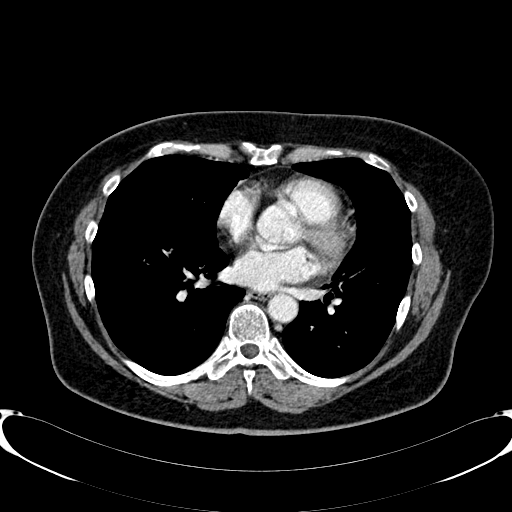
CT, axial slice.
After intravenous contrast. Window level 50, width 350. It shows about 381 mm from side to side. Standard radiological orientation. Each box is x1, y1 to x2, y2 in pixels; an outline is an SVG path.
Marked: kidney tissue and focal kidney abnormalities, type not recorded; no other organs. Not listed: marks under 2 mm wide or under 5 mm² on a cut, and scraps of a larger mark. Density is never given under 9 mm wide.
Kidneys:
No kidney is on this slice, which lies about 12 cm above the level of the kidneys.